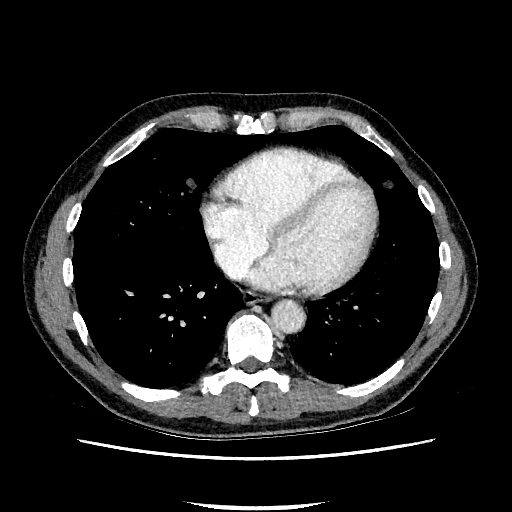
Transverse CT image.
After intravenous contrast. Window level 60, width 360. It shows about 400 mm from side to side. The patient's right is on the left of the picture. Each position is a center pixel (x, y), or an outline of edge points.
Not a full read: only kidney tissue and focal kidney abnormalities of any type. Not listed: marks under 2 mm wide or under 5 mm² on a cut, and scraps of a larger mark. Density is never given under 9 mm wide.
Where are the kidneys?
The slice lies above the level of the kidneys, by about 9 cm; no kidney tissue is cut.
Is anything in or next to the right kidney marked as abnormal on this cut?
No.
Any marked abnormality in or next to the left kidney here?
No.